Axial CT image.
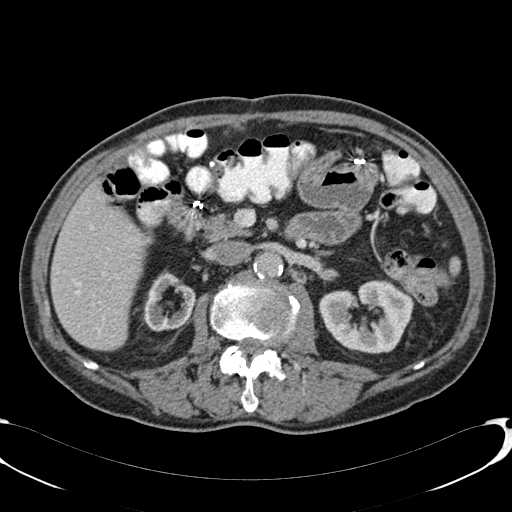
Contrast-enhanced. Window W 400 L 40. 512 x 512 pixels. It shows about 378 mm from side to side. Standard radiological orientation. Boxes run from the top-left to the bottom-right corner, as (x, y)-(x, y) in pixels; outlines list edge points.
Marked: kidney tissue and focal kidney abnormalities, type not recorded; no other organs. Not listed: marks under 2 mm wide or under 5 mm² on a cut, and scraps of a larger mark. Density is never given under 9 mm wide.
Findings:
The right renal parenchyma is at (143, 273)-(197, 333). Left kidney (318, 278)-(415, 356).
No focal abnormality is marked in either kidney on this image.